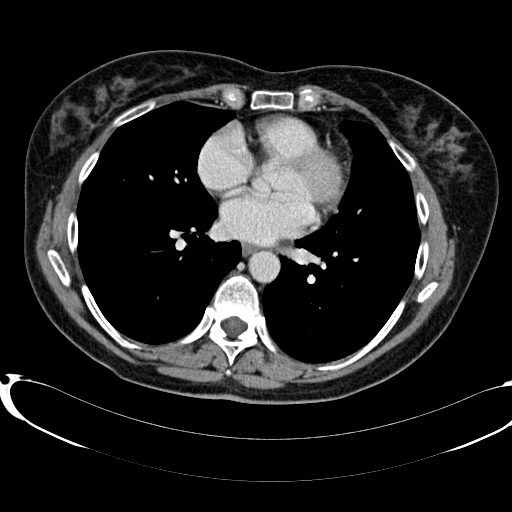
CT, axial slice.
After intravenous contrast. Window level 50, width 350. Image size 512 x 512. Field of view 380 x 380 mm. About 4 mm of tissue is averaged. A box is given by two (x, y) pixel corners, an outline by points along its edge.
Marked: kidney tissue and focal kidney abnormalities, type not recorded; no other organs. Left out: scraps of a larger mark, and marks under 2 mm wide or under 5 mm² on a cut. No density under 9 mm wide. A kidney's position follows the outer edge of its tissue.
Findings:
The slice lies above the level of the kidneys, by about 13 cm; no kidney tissue is cut.